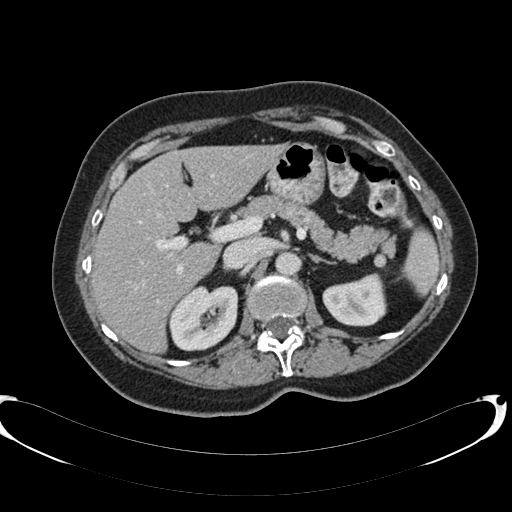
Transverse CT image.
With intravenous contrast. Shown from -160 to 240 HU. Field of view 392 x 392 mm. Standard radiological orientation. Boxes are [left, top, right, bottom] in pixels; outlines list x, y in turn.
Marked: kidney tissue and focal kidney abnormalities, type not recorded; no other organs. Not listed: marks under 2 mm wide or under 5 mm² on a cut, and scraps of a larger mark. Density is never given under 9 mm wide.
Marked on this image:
The right renal parenchyma is at [169, 284, 240, 353]. Left kidney [321, 274, 387, 328], cut through its upper pole.
No lesion is recorded in either kidney on this cut.